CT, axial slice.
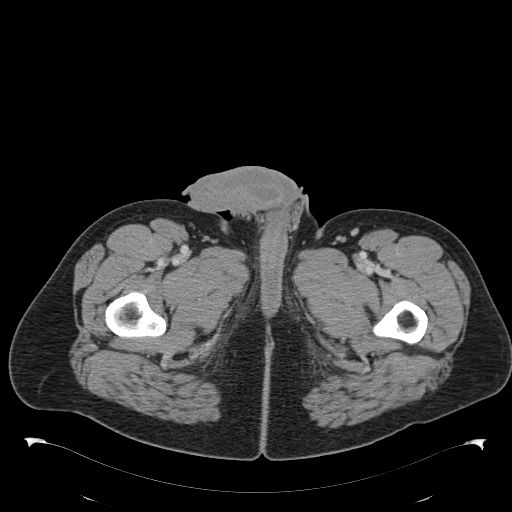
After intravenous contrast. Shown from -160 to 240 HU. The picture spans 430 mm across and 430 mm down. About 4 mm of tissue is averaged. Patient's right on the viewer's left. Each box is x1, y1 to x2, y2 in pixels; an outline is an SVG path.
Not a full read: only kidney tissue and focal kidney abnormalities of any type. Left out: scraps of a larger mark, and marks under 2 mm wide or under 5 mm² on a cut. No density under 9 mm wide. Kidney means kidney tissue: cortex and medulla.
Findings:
The slice lies below the level of the kidneys, by about 28 cm; no kidney tissue is cut.